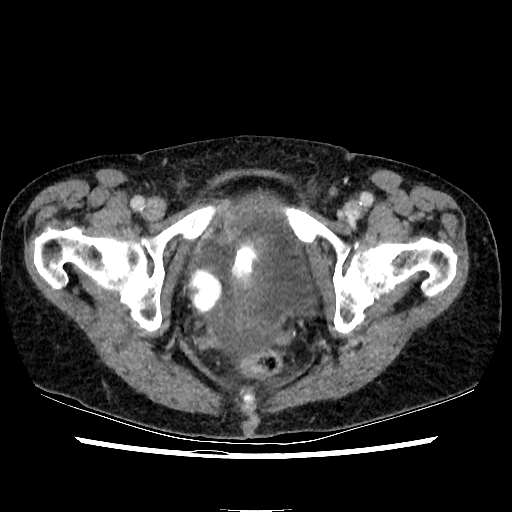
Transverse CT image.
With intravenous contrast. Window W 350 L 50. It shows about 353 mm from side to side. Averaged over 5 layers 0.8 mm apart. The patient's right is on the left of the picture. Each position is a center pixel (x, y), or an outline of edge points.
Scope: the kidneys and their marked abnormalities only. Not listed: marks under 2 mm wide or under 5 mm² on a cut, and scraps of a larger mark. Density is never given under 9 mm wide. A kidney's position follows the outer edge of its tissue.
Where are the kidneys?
This slice is roughly 16 cm below the level of the kidneys and shows no kidney.
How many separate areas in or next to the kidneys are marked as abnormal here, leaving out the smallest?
None.